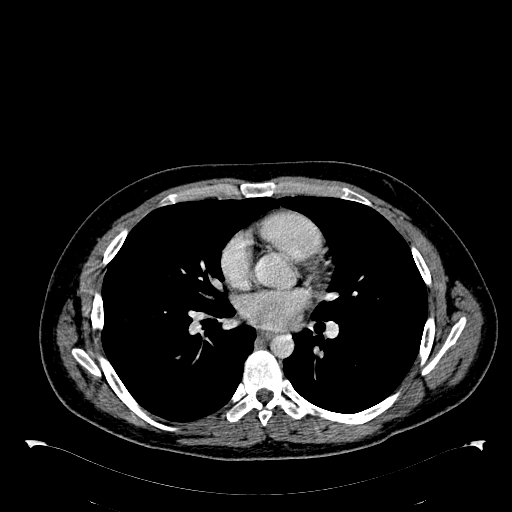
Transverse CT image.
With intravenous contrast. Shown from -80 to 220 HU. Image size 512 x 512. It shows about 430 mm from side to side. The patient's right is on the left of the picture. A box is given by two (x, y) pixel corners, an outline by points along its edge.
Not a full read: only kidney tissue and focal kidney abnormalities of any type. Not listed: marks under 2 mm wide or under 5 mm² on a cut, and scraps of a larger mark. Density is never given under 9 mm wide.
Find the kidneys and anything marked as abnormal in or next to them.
No kidney is on this slice, which lies about 14 cm above the level of the kidneys.